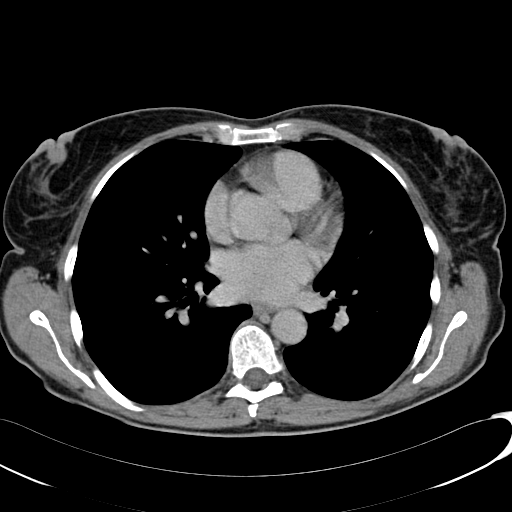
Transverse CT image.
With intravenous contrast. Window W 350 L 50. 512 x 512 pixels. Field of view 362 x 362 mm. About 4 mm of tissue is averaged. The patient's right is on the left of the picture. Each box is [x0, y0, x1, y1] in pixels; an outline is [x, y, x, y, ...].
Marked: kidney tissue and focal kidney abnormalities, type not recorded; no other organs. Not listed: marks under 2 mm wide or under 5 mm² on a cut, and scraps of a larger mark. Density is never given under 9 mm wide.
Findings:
The slice lies above the level of the kidneys, by roughly 9 cm; no kidney tissue is cut.